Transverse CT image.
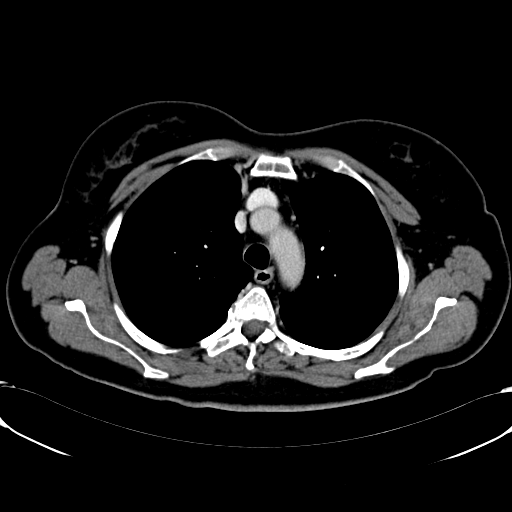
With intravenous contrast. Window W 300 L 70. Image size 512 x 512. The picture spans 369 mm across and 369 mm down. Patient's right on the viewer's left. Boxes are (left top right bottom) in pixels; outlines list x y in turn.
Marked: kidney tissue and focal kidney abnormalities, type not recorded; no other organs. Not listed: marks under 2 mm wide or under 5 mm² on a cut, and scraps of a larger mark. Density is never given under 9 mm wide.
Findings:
The slice lies above the level of the kidneys, by roughly 19 cm; no kidney tissue is cut.